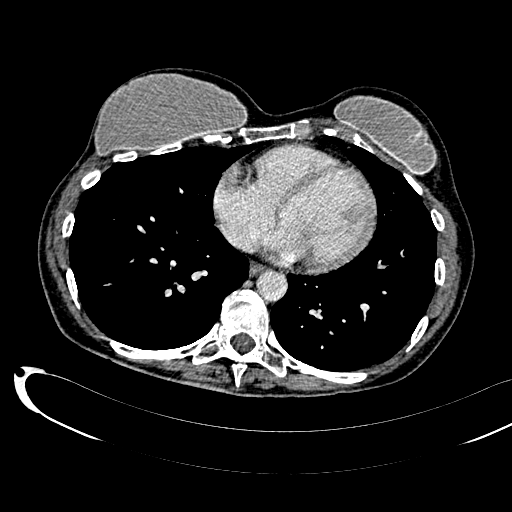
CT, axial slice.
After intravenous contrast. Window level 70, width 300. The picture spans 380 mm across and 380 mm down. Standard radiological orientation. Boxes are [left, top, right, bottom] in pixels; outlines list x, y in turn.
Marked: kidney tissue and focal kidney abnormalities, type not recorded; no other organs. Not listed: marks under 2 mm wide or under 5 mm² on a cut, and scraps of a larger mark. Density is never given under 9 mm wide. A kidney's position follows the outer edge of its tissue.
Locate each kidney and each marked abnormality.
The slice lies above the level of the kidneys, by about 6 cm; no kidney tissue is cut.